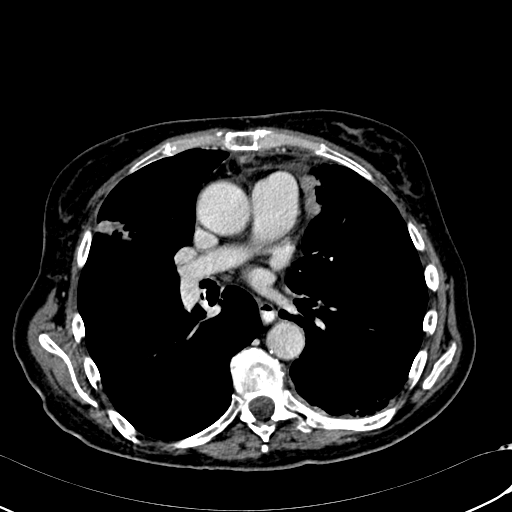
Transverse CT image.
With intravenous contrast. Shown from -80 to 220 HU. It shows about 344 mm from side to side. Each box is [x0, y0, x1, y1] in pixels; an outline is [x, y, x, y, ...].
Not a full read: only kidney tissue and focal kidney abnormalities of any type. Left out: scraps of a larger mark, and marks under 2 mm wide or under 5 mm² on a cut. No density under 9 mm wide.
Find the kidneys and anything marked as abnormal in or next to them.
No kidney is on this slice, which lies roughly 12 cm above the level of the kidneys.